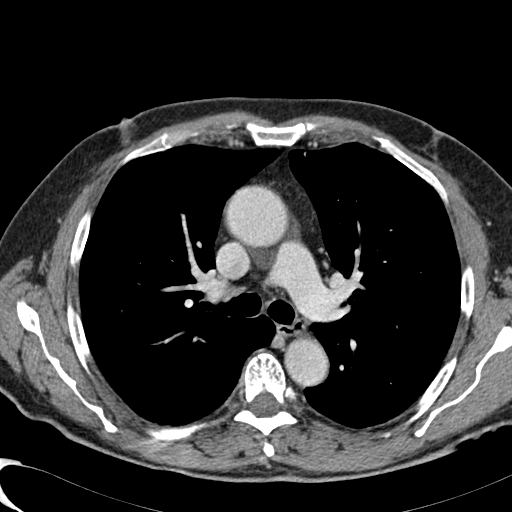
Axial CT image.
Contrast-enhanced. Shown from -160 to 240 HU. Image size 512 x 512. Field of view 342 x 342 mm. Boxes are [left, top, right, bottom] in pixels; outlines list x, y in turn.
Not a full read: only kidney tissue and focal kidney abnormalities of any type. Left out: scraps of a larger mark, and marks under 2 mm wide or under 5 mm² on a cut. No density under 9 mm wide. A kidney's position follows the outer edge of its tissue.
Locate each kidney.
No kidney is on this slice, which lies about 17 cm above the level of the kidneys.
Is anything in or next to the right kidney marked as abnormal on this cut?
No.
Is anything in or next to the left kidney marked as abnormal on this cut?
No.